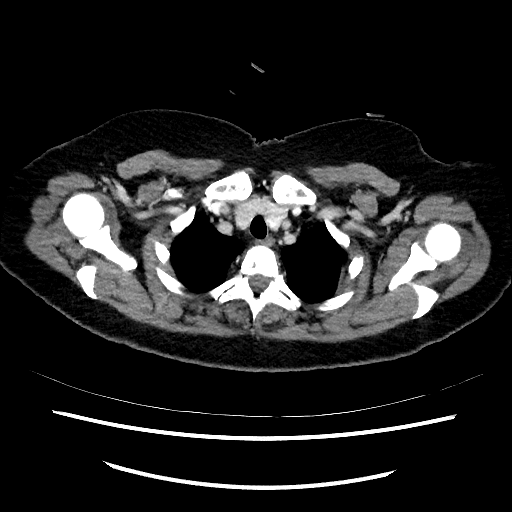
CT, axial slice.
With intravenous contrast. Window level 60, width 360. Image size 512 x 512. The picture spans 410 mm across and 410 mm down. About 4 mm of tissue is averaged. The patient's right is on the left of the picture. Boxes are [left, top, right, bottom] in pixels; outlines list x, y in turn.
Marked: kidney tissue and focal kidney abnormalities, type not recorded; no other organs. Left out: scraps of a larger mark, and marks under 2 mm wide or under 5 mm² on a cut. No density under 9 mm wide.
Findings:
The slice lies above the level of the kidneys, by roughly 23 cm; no kidney tissue is cut.